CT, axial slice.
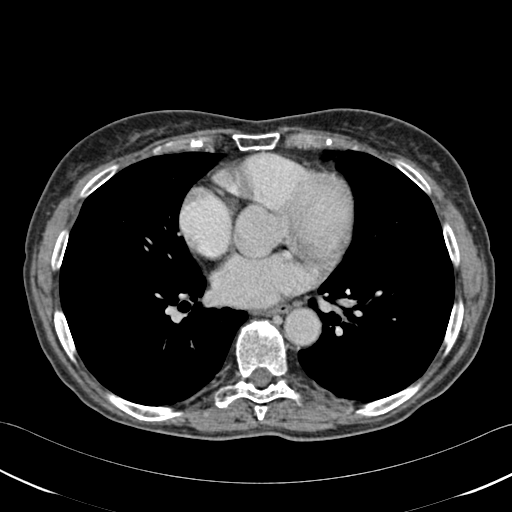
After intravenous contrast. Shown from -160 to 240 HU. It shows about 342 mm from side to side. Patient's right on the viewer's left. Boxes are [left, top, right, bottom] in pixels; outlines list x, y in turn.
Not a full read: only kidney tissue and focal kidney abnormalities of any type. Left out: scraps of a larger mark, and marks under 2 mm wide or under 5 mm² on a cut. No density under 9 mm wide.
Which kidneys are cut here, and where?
This slice is about 11 cm above the level of the kidneys and shows no kidney.
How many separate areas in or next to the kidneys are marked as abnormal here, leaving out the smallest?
None.